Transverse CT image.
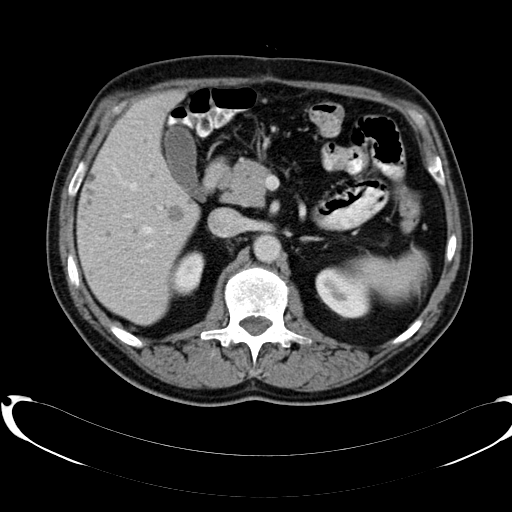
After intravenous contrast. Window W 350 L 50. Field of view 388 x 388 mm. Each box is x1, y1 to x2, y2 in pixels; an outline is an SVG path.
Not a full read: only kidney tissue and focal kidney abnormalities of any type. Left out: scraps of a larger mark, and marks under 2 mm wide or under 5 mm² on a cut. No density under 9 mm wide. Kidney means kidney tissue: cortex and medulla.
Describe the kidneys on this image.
Right kidney tissue: outline M191 253H199L202 256L203 268L201 278L199 279L198 285L195 288L190 290L189 292H179L176 289V287L174 286L173 281L174 273L176 272V269L182 259H184L186 256L190 255Z, cut through its upper pole. Left kidney tissue: outline M325 269H336L337 271L343 273L345 276L350 278L356 284L364 286V288L367 290L369 300V306L366 313L361 315L360 317L355 318L343 317L342 315L335 313L323 302L318 293L317 277L318 274L324 271Z, at the level of its upper pole.
No focal abnormality is marked in either kidney on this image.